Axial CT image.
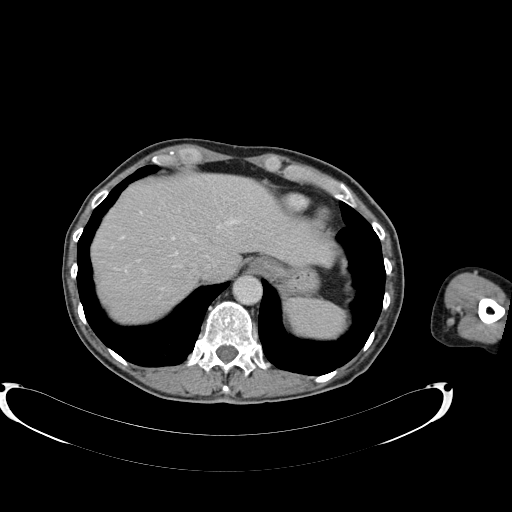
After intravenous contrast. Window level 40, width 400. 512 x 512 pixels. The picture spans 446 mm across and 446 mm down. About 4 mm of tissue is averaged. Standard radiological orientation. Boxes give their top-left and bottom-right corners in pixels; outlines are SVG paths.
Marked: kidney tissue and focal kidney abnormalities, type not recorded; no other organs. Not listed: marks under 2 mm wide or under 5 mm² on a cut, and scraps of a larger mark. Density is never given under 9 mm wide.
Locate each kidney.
The slice lies above the level of the kidneys, by about 3 cm; no kidney tissue is cut.
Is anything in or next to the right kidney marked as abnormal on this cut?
No.
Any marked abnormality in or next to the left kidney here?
No.